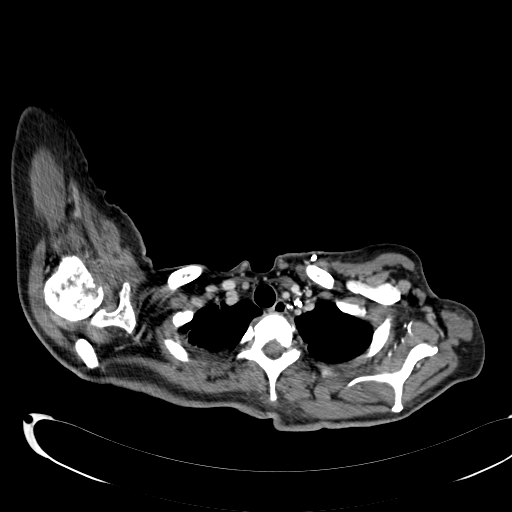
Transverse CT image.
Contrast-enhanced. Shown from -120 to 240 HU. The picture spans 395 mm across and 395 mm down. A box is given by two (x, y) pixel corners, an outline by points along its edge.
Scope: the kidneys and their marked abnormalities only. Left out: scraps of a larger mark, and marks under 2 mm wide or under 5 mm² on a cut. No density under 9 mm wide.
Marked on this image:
The slice lies above the level of the kidneys, by about 20 cm; no kidney tissue is cut.